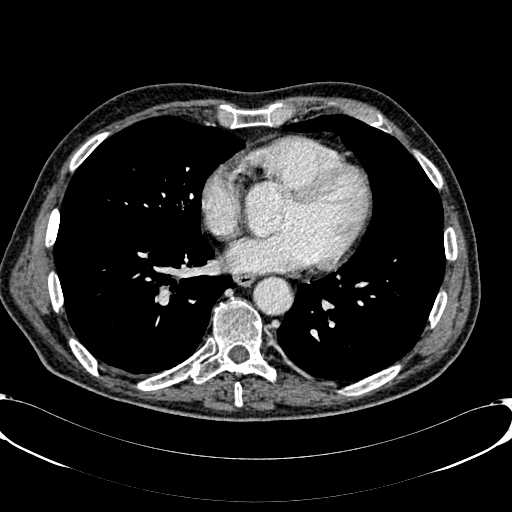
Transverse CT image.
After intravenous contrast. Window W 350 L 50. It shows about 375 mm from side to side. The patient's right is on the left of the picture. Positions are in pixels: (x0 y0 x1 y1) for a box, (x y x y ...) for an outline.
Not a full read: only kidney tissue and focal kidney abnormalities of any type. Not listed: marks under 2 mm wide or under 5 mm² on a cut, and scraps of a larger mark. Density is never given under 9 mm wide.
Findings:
No kidney is on this slice, which lies about 10 cm above the level of the kidneys.